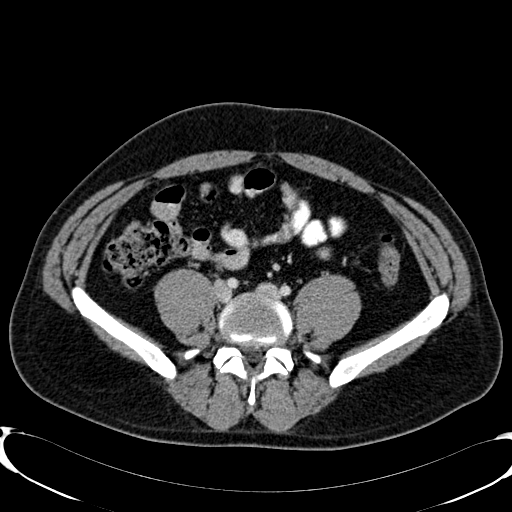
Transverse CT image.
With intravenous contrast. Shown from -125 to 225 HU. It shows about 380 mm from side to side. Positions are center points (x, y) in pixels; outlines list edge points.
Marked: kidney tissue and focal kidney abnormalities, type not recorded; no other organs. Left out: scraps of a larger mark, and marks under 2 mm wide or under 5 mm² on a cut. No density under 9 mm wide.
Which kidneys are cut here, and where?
The slice lies below the level of the kidneys, by roughly 9 cm; no kidney tissue is cut.
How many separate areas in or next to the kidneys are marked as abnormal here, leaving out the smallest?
None.